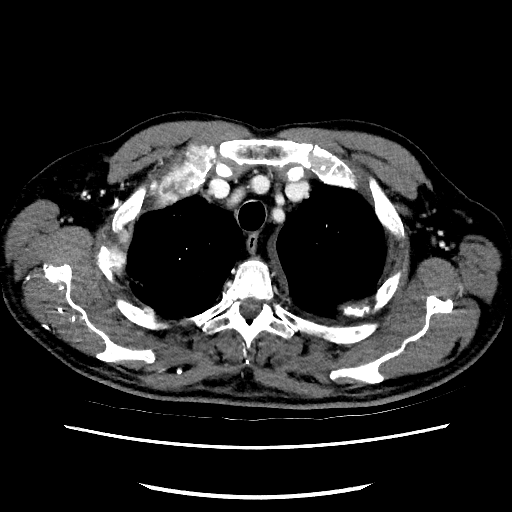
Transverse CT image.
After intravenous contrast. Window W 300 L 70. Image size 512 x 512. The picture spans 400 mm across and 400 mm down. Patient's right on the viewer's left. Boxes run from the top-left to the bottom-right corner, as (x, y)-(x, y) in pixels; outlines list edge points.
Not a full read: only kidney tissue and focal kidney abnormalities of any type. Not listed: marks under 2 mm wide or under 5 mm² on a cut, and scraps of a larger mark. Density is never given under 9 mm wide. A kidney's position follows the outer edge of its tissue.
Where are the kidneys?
This slice is about 21 cm above the level of the kidneys and shows no kidney.
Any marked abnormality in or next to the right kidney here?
No.
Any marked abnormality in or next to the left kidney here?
No.